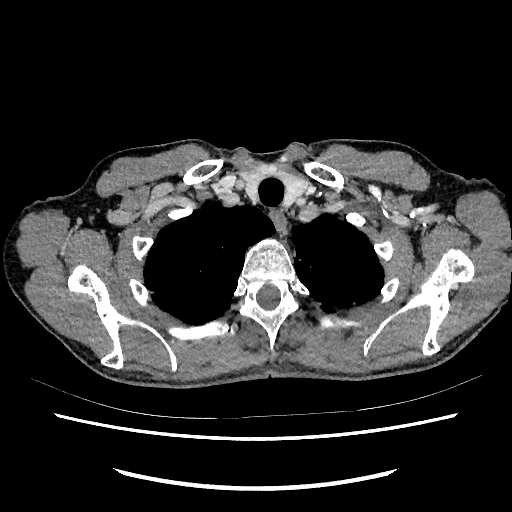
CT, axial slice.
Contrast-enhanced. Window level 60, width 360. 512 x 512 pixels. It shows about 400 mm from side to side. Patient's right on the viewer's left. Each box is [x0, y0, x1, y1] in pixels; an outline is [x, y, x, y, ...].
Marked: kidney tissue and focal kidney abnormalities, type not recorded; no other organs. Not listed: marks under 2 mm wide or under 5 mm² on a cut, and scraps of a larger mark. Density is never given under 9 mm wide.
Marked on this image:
The slice lies above the level of the kidneys, by roughly 25 cm; no kidney tissue is cut.